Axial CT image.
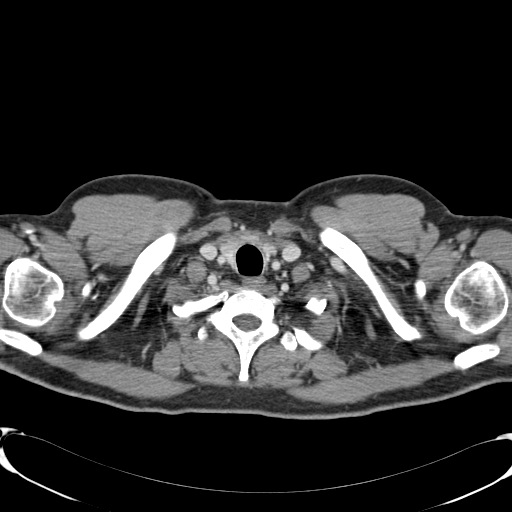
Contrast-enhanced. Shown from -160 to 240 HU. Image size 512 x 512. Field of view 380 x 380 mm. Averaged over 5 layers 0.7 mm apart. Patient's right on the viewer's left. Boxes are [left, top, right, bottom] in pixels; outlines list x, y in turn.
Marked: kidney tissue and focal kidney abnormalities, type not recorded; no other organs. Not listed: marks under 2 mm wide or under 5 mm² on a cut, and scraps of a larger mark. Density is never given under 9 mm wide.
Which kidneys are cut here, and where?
No kidney is on this slice, which lies about 25 cm above the level of the kidneys.
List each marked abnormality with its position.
None.